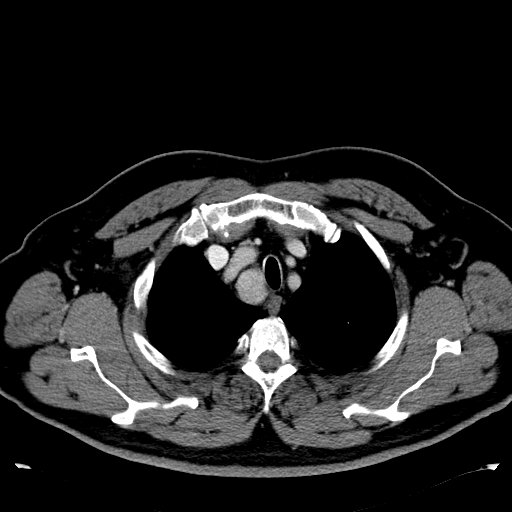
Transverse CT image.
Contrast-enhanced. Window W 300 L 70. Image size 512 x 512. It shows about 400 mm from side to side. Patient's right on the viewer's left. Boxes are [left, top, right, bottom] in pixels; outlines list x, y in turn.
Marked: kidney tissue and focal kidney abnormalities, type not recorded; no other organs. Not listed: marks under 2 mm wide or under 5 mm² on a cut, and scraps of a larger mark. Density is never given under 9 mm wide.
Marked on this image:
The slice lies above the level of the kidneys, by about 24 cm; no kidney tissue is cut.